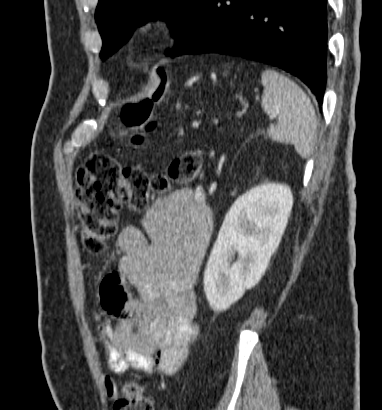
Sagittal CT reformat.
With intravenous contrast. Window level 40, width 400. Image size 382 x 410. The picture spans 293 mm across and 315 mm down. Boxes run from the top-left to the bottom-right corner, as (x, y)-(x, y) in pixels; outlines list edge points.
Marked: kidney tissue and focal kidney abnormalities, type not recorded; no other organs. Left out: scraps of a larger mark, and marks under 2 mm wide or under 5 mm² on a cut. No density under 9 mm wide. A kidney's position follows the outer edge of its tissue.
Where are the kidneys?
Left kidney tissue: outline (264, 182) (277, 182) (279, 184) (287, 184) (293, 190) (294, 203) (293, 209) (290, 214) (289, 222) (282, 236) (281, 242) (278, 245) (276, 252) (270, 259) (269, 266) (266, 269) (264, 276) (259, 283) (251, 289) (249, 289) (229, 309) (222, 313) (215, 313) (210, 308) (204, 289) (204, 274) (209, 256) (212, 253) (213, 246) (222, 226) (223, 219) (230, 208) (233, 206) (235, 200) (250, 188) (253, 188) (257, 184) (262, 184).
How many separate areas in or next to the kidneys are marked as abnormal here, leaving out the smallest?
None.
The left kidney shows no marked focal abnormality here.